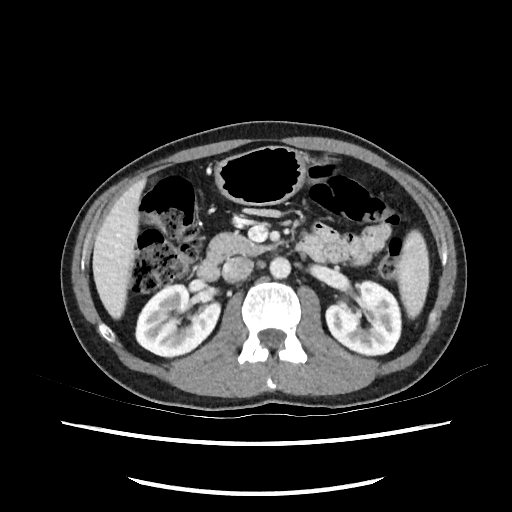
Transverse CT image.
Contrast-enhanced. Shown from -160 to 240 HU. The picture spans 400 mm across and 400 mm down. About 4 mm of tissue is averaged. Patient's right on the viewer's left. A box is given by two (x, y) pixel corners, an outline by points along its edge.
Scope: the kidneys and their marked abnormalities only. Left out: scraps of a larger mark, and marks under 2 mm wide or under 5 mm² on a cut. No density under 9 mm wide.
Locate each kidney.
Right kidney tissue: outline (179, 284) (182, 285) (188, 291) (187, 306) (181, 310) (178, 309) (172, 312) (172, 315) (174, 318) (182, 318) (182, 323) (177, 327) (179, 329) (186, 328) (191, 323) (191, 318) (193, 317) (193, 315) (201, 313) (213, 303) (218, 303) (220, 305) (220, 311) (214, 328) (207, 338) (195, 349) (183, 356) (160, 356) (148, 350) (137, 340) (136, 330) (140, 318) (140, 313) (145, 305) (158, 293) (170, 285), at the level of its middle third. Left kidney tissue: outline (366, 281) (385, 288) (393, 297) (399, 310) (401, 321) (400, 336) (392, 351) (381, 356) (364, 356) (342, 346) (332, 335) (327, 326) (326, 310) (330, 306) (342, 306) (349, 314) (352, 314) (355, 317) (359, 324) (359, 327) (362, 330) (369, 330) (371, 328) (372, 324) (370, 316) (363, 309) (362, 305) (361, 284); the slice crosses its middle third.
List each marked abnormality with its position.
No focal lesion is recorded in either kidney on this cut.